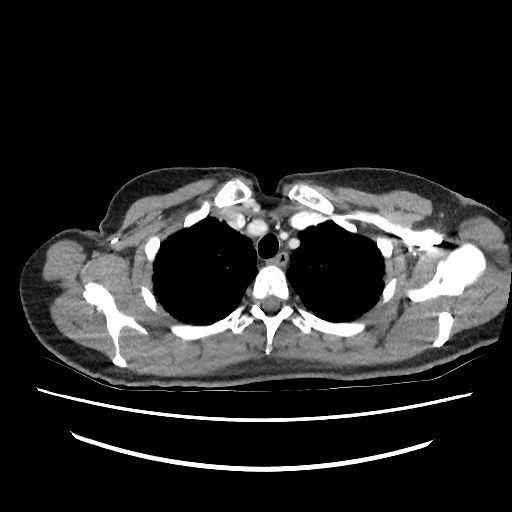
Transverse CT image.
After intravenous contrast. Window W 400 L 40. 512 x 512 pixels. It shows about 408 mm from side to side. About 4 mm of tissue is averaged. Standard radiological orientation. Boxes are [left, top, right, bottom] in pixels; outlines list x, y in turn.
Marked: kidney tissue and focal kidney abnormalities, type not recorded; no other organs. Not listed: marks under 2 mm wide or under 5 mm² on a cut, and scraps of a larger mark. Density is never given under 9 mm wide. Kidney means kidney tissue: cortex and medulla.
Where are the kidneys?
This slice is roughly 23 cm above the level of the kidneys and shows no kidney.
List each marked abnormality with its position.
None.